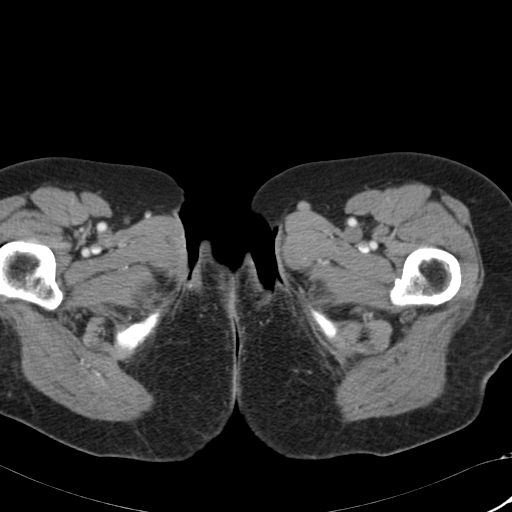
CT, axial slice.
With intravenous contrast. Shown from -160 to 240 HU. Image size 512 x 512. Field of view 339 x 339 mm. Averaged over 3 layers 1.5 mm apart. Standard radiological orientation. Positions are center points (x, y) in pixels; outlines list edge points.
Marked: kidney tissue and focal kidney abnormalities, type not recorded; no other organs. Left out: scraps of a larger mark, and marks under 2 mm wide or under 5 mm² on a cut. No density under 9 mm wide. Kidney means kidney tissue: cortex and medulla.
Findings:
No kidney is on this slice, which lies about 24 cm below the level of the kidney.